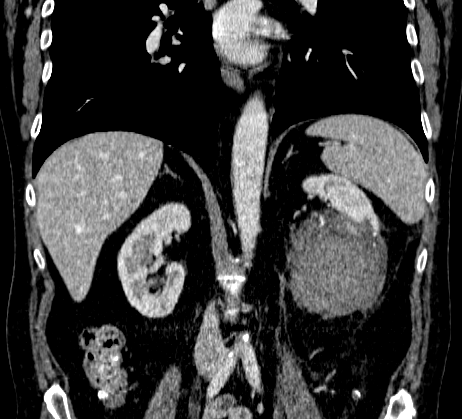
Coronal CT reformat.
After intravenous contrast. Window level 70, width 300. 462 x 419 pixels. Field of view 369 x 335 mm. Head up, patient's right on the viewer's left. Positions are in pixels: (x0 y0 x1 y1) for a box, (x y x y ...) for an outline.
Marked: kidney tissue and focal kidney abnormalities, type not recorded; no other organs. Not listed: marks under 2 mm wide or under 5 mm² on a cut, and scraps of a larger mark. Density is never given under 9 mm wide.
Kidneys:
Right kidney tissue: outline (175 203 179 205 185 205 190 212 190 227 181 235 172 233 166 236 162 244 162 256 164 258 164 262 158 265 159 264 159 259 156 257 149 266 151 269 155 269 152 270 149 273 147 278 151 282 160 282 164 280 166 278 167 265 171 261 177 261 184 265 185 282 184 287 172 312 166 317 157 317 152 319 150 317 145 317 142 315 128 302 123 291 120 278 118 276 118 256 120 254 120 250 123 243 126 241 126 239 131 234 132 231 135 230 142 220 144 220 147 216 149 216 158 208 164 205 173 205). Left kidney tissue: outline (319 175 337 175 345 178 359 188 370 200 376 217 379 219 381 235 375 234 375 230 373 229 372 224 360 224 358 222 353 222 350 218 341 212 329 210 330 208 328 204 318 193 305 193 301 188 301 182 305 178 316 177).
Focal abnormality of the left kidney, 88 x 83 mm, outline (325 210 342 212 349 216 354 222 374 224 373 228 376 230 375 233 377 235 380 235 385 242 388 254 387 268 381 285 379 302 376 302 365 312 352 312 348 315 343 315 340 317 328 317 323 319 324 315 321 312 309 312 306 306 300 304 301 302 299 298 296 297 293 292 294 288 289 280 288 254 295 244 293 242 294 235 299 227 310 216 318 212 323 212); mean about 55 HU, lower than the kidney tissue beside it (about 140 HU).
No focal abnormality is recorded in the right kidney on this cut.